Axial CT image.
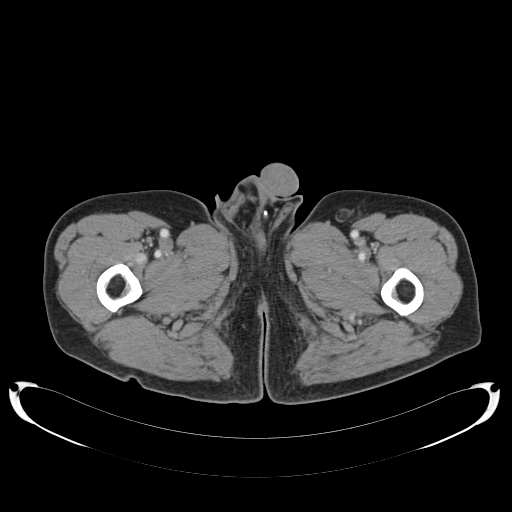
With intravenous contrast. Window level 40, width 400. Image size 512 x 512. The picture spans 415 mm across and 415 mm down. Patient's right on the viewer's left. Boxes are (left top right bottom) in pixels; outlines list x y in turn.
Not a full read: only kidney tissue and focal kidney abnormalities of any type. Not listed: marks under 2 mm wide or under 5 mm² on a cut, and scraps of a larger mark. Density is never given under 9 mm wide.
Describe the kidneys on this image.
This slice is about 27 cm below the level of the kidneys and shows no kidney.